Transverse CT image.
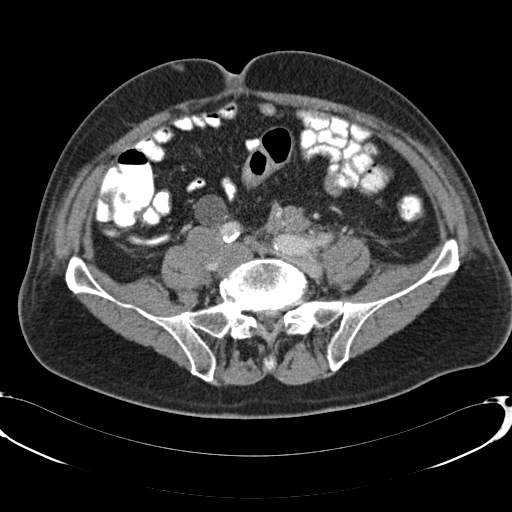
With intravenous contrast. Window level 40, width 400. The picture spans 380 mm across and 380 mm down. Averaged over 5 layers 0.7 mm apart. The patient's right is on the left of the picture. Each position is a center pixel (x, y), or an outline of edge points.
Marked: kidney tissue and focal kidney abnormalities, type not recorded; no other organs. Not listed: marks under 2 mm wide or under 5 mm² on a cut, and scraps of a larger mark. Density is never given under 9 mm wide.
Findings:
No kidney is on this slice, which lies about 6 cm below the level of the kidneys.